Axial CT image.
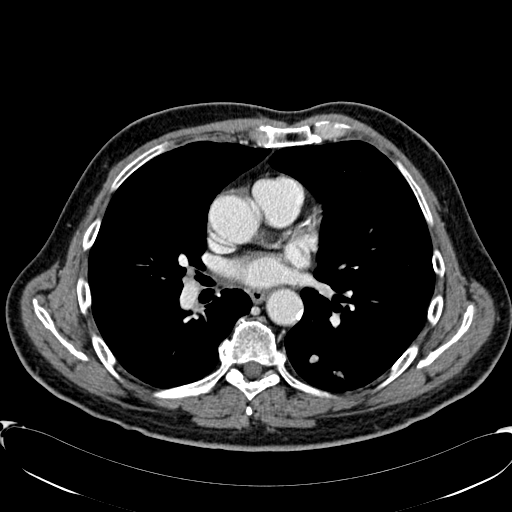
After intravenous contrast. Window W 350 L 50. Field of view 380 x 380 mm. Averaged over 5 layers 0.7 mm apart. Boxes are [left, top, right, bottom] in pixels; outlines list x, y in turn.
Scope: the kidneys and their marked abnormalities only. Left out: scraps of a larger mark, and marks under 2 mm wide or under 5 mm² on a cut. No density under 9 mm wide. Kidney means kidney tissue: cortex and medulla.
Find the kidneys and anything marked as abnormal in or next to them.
The slice lies above the level of the kidney, by about 12 cm; no kidney tissue is cut.